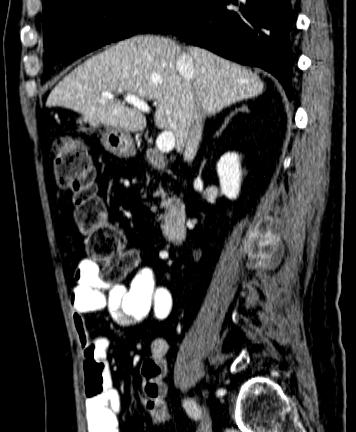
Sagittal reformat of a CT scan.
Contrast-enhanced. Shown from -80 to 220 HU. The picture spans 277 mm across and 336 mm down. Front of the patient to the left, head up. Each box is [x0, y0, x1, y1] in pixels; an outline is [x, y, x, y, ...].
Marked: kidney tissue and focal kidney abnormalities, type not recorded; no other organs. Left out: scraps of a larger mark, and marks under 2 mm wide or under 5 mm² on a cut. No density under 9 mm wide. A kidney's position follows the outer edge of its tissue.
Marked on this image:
The right renal parenchyma is at [213, 150, 245, 201].
The right kidney shows no marked focal abnormality here.